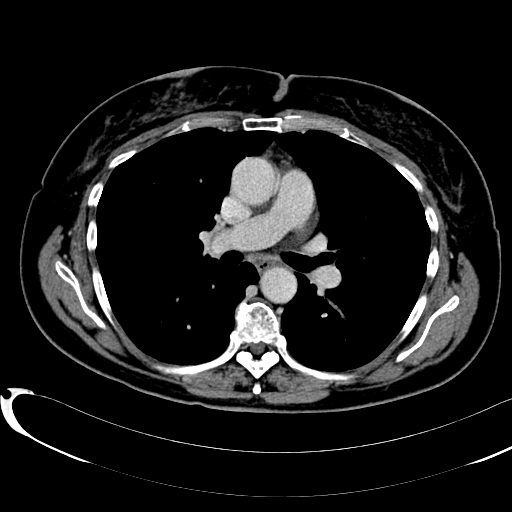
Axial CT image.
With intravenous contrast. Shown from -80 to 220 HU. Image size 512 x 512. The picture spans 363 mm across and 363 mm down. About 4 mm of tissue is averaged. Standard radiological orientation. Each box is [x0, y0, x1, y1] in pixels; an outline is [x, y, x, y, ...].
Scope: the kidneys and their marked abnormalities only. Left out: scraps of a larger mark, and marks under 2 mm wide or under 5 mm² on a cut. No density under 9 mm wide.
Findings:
This slice is roughly 14 cm above the level of the kidneys and shows no kidney.